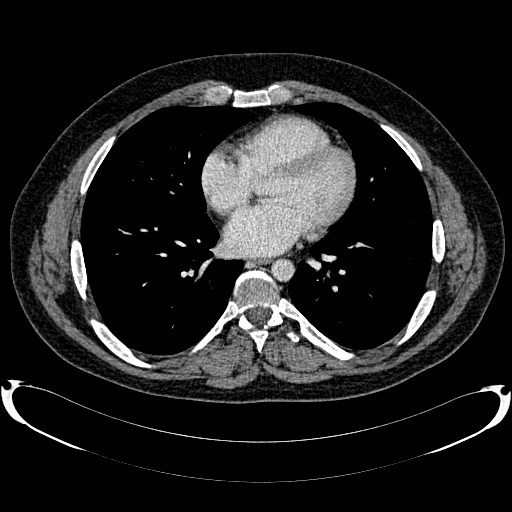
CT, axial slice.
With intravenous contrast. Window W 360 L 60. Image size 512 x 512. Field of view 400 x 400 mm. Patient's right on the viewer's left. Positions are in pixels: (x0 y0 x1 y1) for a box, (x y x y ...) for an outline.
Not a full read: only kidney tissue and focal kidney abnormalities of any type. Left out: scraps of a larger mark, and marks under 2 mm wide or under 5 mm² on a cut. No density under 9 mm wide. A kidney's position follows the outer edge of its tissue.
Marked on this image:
No kidney is on this slice, which lies roughly 12 cm above the level of the kidneys.